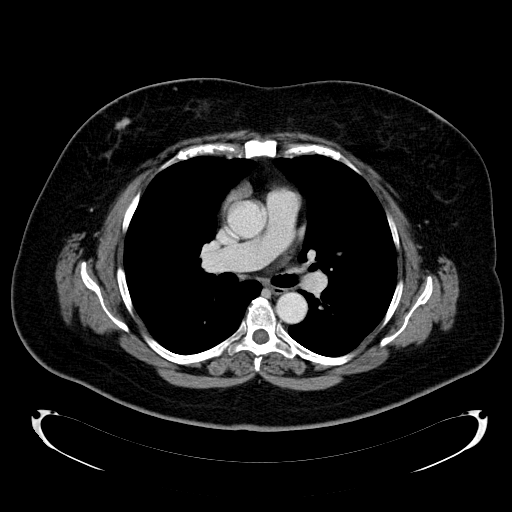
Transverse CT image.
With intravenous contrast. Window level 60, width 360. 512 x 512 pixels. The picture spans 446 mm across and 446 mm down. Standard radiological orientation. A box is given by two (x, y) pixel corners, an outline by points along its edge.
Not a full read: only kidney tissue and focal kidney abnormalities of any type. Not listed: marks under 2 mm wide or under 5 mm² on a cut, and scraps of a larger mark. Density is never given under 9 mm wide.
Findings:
The slice lies above the level of the kidneys, by about 16 cm; no kidney tissue is cut.